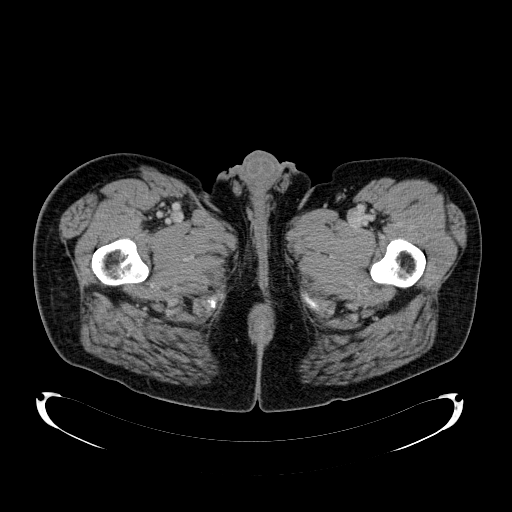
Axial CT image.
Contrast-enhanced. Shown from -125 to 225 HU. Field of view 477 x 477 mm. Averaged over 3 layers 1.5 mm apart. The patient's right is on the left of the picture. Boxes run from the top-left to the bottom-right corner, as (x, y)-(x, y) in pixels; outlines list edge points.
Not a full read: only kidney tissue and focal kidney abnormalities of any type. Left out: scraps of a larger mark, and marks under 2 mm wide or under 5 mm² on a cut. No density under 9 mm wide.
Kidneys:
The slice lies below the level of the kidneys, by about 27 cm; no kidney tissue is cut.